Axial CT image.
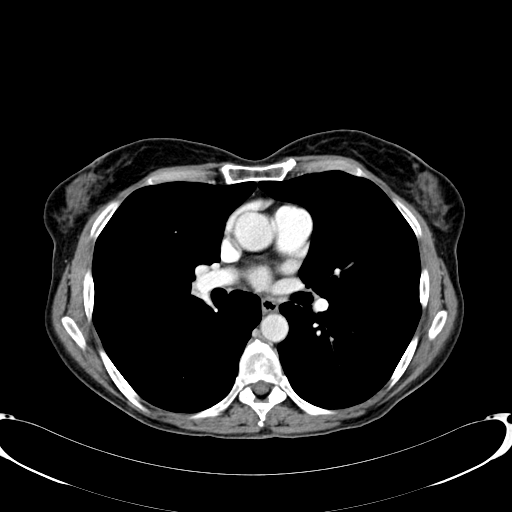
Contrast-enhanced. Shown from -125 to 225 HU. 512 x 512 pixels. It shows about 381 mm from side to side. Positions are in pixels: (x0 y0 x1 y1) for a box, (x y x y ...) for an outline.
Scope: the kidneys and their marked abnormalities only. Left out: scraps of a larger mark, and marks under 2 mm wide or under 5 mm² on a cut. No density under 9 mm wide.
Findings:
The slice lies above the level of the kidneys, by roughly 13 cm; no kidney tissue is cut.